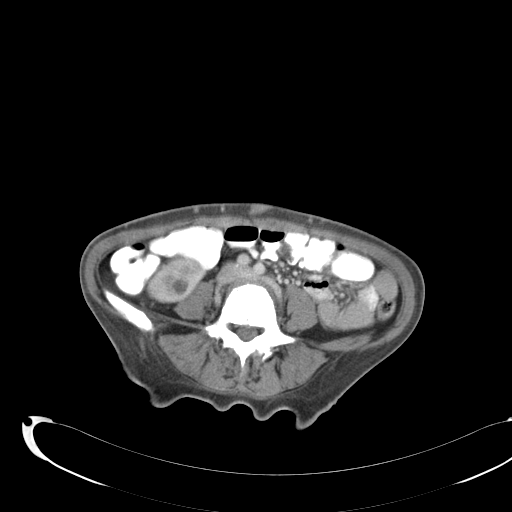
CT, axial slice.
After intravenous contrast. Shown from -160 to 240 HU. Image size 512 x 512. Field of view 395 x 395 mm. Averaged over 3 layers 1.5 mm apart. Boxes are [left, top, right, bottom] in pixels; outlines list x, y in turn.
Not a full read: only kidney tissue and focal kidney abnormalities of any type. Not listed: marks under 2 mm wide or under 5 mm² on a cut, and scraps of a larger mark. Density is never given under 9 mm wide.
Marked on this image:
The right renal parenchyma is at [147, 259, 206, 304], at the level of its lower pole. The left kidney is not seen on this cut.
10 x 10 mm abnormality of the right kidney, at [173, 279, 188, 294]; mean about 10 HU, close to water in density.